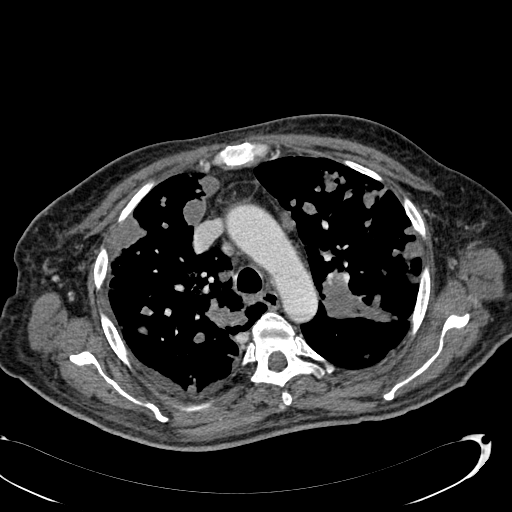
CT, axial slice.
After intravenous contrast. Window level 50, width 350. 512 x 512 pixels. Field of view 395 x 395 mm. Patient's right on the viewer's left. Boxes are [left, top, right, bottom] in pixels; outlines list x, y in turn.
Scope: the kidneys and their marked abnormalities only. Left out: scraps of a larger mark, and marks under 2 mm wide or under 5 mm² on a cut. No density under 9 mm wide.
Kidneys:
This slice is about 18 cm above the level of the kidneys and shows no kidney.